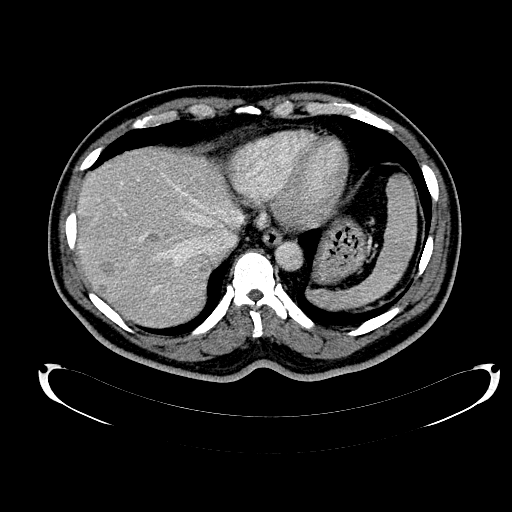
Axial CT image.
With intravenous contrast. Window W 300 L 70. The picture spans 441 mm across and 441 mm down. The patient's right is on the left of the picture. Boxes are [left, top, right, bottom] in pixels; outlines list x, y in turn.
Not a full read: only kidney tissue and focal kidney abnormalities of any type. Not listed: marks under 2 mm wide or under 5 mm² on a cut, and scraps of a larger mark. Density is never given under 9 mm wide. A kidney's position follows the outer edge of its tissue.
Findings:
This slice is about 4 cm above the level of the kidneys and shows no kidney.